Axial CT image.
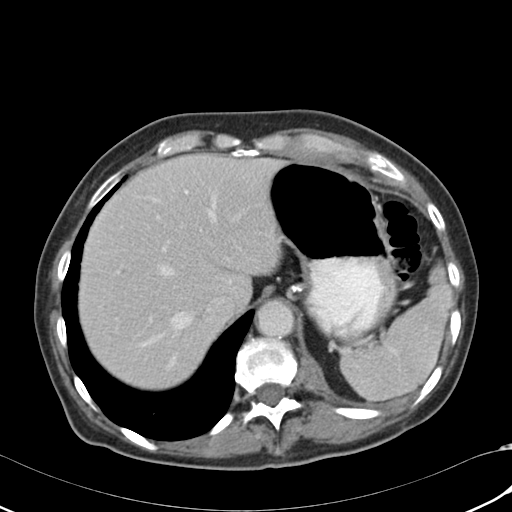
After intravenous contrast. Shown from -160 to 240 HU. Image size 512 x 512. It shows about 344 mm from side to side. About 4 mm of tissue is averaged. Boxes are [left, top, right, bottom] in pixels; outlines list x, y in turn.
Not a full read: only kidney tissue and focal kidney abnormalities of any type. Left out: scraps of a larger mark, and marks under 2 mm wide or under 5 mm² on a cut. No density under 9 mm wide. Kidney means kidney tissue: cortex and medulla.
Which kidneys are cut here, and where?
The slice lies above the level of the kidneys, by less than 3 cm; no kidney tissue is cut.
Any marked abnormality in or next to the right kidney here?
No.
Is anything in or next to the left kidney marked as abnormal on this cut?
No.